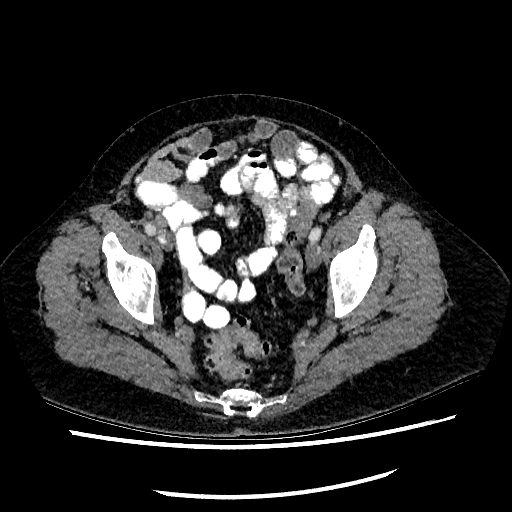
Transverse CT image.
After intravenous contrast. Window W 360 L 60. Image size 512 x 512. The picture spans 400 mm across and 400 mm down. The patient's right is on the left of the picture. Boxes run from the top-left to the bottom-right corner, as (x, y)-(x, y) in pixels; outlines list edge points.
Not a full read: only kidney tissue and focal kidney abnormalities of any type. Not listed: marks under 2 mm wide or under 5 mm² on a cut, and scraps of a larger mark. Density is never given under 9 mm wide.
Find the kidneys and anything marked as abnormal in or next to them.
The slice lies below the level of the kidneys, by roughly 10 cm; no kidney tissue is cut.